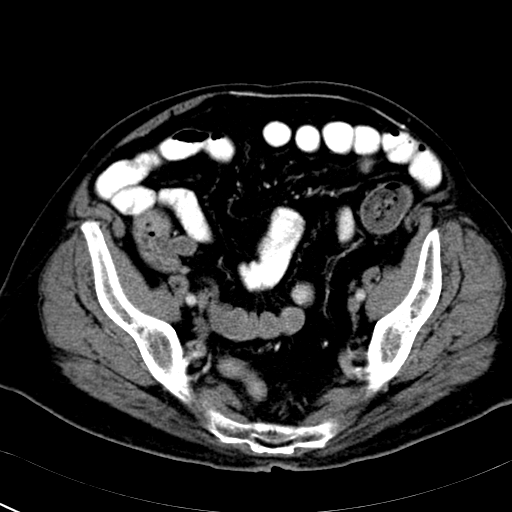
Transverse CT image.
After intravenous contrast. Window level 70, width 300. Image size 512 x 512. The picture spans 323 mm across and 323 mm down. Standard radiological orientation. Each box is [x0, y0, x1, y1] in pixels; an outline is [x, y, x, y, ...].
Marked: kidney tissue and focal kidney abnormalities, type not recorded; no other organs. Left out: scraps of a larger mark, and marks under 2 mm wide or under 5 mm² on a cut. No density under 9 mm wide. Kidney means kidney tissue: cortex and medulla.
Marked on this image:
This slice is roughly 10 cm below the level of the kidneys and shows no kidney.